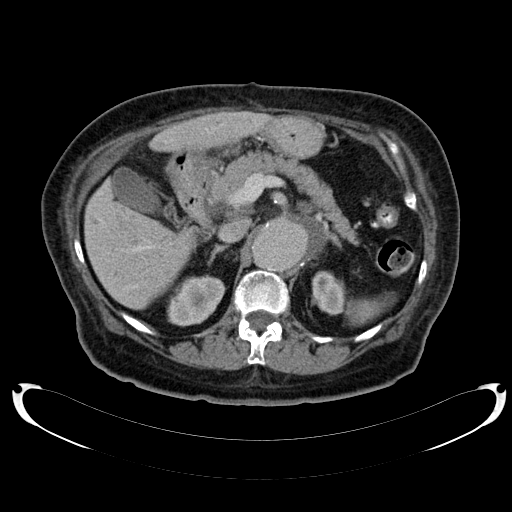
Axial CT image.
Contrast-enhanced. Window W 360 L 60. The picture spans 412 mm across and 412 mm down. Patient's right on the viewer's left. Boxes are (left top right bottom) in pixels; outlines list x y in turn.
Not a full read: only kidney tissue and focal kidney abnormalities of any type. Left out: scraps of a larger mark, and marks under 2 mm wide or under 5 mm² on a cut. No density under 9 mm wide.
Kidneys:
Right kidney tissue: (167 274 227 328); the slice crosses its upper third. Left kidney (310 269 346 316), cut through its upper third.
[{"finding": "lesion", "kidney": "right", "notes": "smaller than 5 mm in this plane", "location": "(173 297 180 304)"},
{"finding": "lesion", "kidney": "right", "notes": "under 5 mm on this cut", "location": "(224 284 231 290)"},
{"finding": "lesion", "kidney": "left", "site": "anteromedial part", "size": "0.7 x 0.6 cm", "location": "(318 276 327 287)"}]